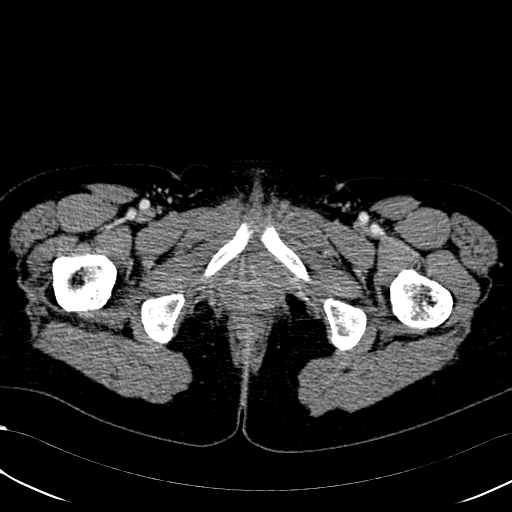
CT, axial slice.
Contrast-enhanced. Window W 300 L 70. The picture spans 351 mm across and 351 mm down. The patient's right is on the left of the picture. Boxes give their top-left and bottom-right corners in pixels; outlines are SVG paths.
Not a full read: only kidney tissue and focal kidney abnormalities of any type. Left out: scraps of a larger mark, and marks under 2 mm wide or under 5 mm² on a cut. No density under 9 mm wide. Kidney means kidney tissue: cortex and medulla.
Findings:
The slice lies below the level of the kidneys, by about 22 cm; no kidney tissue is cut.